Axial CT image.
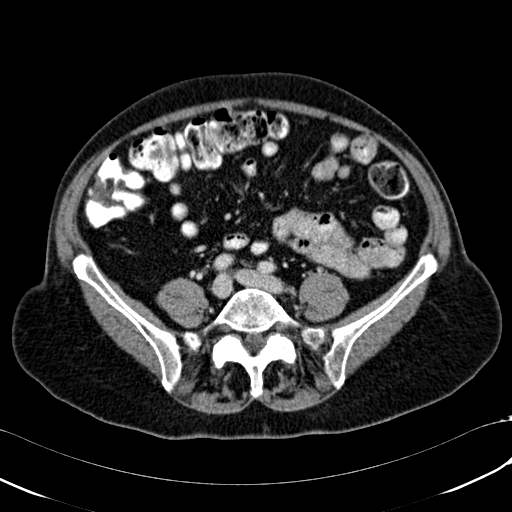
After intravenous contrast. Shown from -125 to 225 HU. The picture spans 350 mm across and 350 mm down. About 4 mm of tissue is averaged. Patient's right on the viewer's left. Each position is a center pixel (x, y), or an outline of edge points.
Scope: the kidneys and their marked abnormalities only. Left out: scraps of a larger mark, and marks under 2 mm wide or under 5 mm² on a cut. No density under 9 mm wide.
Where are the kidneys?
The slice lies below the level of the kidneys, by roughly 3 cm; no kidney tissue is cut.
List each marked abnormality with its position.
None.